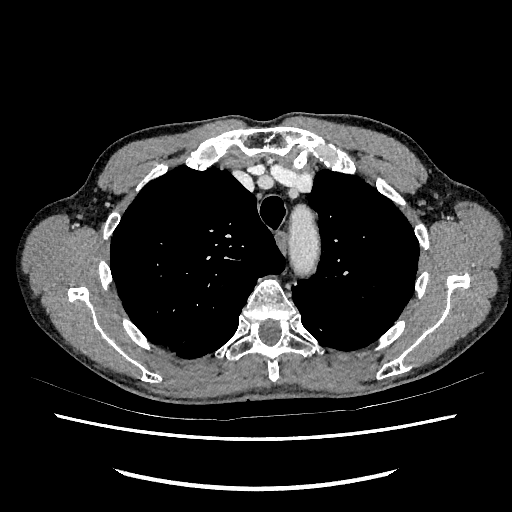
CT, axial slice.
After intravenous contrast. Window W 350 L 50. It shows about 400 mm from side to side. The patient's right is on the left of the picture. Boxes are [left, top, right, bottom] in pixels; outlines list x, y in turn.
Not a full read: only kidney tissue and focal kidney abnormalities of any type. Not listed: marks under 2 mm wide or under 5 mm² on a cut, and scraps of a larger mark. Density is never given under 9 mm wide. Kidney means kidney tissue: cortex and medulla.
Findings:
No kidney is on this slice, which lies roughly 21 cm above the level of the kidneys.